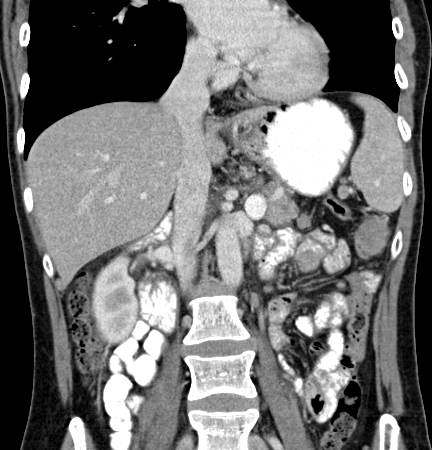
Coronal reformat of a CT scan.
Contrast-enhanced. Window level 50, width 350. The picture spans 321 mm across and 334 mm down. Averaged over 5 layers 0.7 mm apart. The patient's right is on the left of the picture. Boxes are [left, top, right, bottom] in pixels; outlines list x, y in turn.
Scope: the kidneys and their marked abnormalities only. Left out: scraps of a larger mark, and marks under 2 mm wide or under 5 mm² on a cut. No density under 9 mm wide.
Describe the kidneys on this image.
Right kidney [92, 255, 140, 345]. No left kidney on this image.
No focal abnormality is marked in the right kidney on this image.